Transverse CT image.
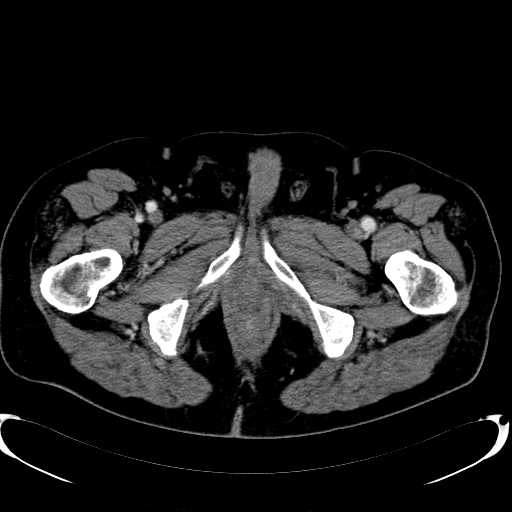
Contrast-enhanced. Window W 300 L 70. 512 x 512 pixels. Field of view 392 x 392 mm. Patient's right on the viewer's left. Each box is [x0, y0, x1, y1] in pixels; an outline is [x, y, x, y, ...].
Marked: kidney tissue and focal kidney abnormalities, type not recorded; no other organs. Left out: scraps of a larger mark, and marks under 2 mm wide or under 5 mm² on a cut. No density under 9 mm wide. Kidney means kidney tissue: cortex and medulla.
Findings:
This slice is about 19 cm below the level of the kidneys and shows no kidney.